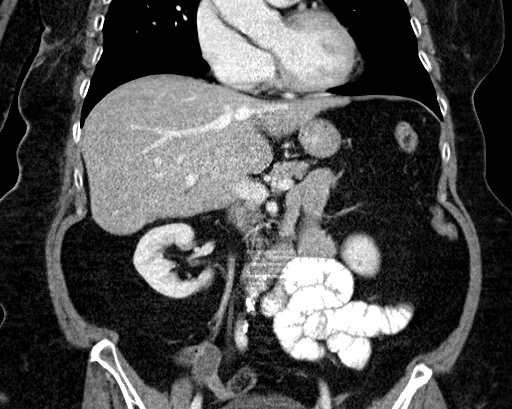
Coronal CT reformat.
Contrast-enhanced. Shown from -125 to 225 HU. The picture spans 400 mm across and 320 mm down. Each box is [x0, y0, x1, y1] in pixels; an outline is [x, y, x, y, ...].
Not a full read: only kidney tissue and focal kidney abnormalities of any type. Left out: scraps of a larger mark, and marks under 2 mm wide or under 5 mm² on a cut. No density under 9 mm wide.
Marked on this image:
Right kidney tissue: outline [173, 223, 182, 223, 187, 226, 190, 226, 190, 229, 194, 233, 194, 238, 182, 245, 165, 247, 158, 250, 164, 254, 164, 258, 168, 263, 172, 274, 183, 280, 192, 280, 200, 277, 207, 271, 212, 273, 212, 279, 210, 283, 196, 290, 188, 297, 182, 299, 172, 298, 157, 292, 140, 274, 134, 264, 134, 255, 142, 238, 154, 228]. Left kidney tissue: outline [358, 235, 371, 239, 378, 249, 379, 266, 378, 270, 374, 275, 363, 275, 352, 270, 343, 259, 342, 252, 347, 241, 350, 238].